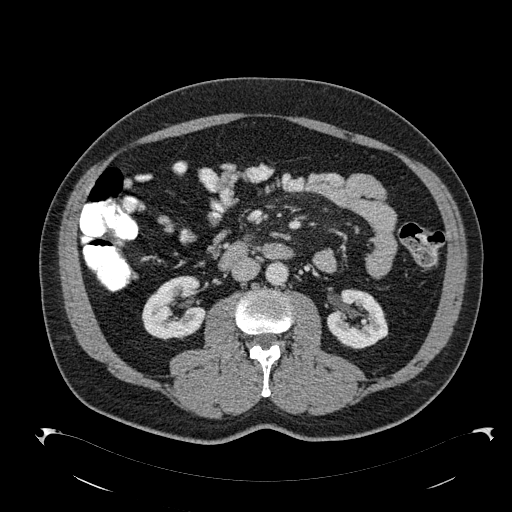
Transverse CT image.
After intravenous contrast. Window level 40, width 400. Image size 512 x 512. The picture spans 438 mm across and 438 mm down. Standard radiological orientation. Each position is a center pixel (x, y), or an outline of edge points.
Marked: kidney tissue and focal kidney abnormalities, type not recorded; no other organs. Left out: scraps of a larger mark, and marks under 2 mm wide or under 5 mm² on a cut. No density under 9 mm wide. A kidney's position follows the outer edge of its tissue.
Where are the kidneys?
Right kidney tissue: outline (176, 277) (194, 278) (198, 280) (198, 287) (193, 291) (180, 291) (168, 299) (168, 307) (166, 309) (167, 316) (174, 321) (179, 321) (192, 308) (200, 308) (206, 311) (205, 319) (198, 328) (189, 335) (179, 338) (157, 338) (147, 332) (144, 321) (142, 319) (142, 312) (145, 309) (146, 303) (152, 295) (165, 284) (179, 279); the slice crosses its interpolar region. Left kidney tissue: outline (344, 290) (356, 290) (362, 293) (366, 293) (371, 296) (381, 307) (388, 327) (387, 335) (384, 339) (376, 341) (368, 346) (354, 347) (345, 344) (335, 337) (328, 325) (328, 317) (333, 312) (340, 312) (342, 314) (342, 318) (346, 322) (346, 325) (349, 327) (357, 329) (361, 326) (368, 326) (371, 323) (371, 320) (367, 315) (366, 311) (359, 304) (354, 302) (346, 302) (344, 300).
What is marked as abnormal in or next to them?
The left kidney shows no marked focal lesion here.